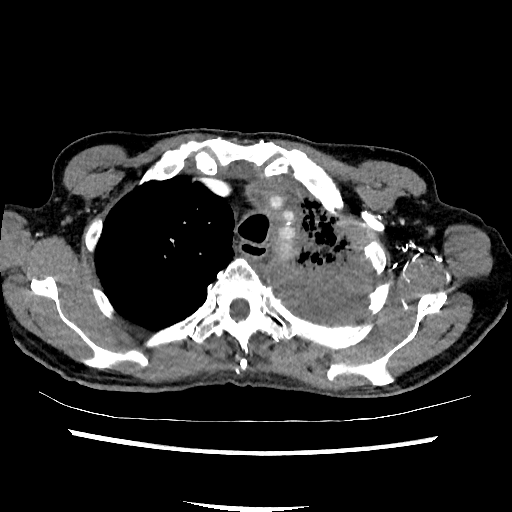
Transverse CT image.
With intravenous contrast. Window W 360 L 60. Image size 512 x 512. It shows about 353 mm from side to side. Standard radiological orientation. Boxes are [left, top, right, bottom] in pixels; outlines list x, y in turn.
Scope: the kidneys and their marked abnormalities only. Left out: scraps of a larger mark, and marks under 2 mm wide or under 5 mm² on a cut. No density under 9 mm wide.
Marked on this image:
This slice is about 19 cm above the level of the kidneys and shows no kidney.